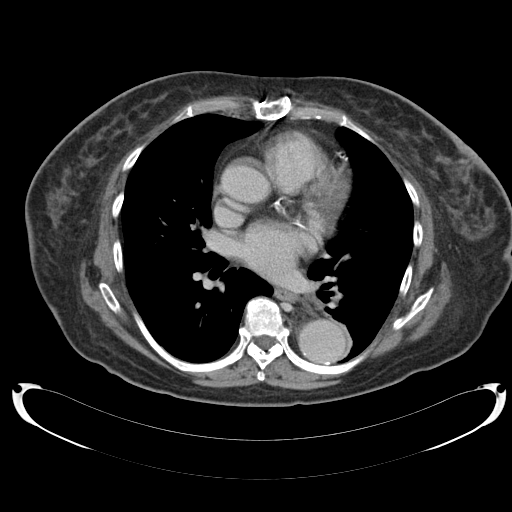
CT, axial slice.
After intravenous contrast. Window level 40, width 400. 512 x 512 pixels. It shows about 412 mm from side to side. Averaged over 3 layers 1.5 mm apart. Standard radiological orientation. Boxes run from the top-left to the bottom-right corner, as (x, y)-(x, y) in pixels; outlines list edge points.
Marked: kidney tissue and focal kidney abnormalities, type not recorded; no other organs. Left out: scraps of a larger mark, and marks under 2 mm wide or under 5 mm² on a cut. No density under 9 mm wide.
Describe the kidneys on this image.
The slice lies above the level of the kidneys, by roughly 12 cm; no kidney tissue is cut.